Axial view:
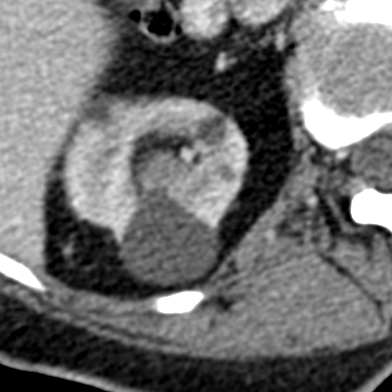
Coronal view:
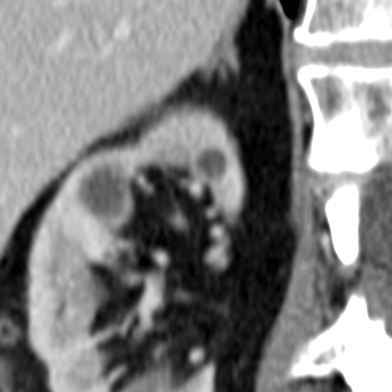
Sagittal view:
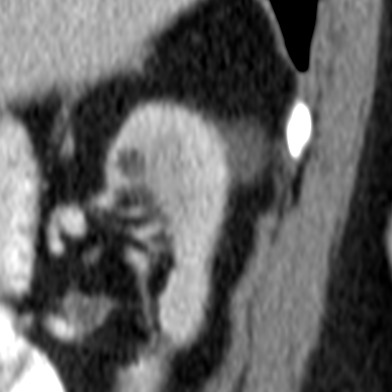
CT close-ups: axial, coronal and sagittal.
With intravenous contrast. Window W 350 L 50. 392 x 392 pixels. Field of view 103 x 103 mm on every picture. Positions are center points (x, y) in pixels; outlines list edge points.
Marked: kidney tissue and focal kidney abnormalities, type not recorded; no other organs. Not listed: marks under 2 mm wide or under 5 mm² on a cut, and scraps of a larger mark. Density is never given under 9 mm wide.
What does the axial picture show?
Right kidney tissue: outline (111, 97) (135, 97) (137, 99) (169, 97) (181, 99) (184, 102) (199, 102) (218, 112) (216, 117) (206, 120) (197, 132) (200, 139) (209, 145) (216, 145) (225, 136) (225, 123) (228, 120) (235, 125) (243, 141) (248, 144) (248, 170) (243, 175) (243, 187) (238, 190) (235, 198) (225, 208) (225, 213) (220, 216) (217, 229) (210, 229) (195, 219) (169, 196) (162, 186) (147, 189) (141, 195) (138, 201) (138, 211) (133, 216) (121, 245) (115, 245) (113, 234) (106, 227) (93, 224) (75, 211) (69, 201) (67, 190) (67, 153) (77, 128) (86, 117) (95, 120) (102, 127) (108, 125) (113, 120) (113, 112) (110, 108); the slice crosses its upper pole.
| Finding and side | Description | Size on this cut | Attenuation | Position |
|---|---|---|---|---|
| focal lesion, right kidney | anterolateral part | 11 x 9 mm | - | center (96, 106) |
| focal lesion, right kidney | posterior part | 27 x 26 mm | mean about 10 HU, close to water in density | center (170, 234) |
| focal lesion, right kidney | anteromedial part | 9 x 7 mm | - | center (212, 130) |
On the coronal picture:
Right kidney tissue: in two parts, outline (181, 115) (195, 115) (215, 121) (227, 135) (237, 157) (241, 178) (239, 202) (232, 212) (226, 212) (211, 188) (211, 180) (222, 170) (225, 163) (223, 156) (217, 150) (207, 150) (199, 159) (204, 182) (198, 182) (180, 172) (155, 167) (147, 168) (144, 176) (135, 178) (127, 185) (123, 184) (118, 173) (105, 168) (90, 175) (83, 187) (83, 195) (87, 203) (102, 217) (114, 215) (117, 211) (122, 212) (122, 223) (118, 233) (95, 266) (93, 283) (102, 349) (108, 370) (114, 377) (114, 382) (111, 391) (55, 391) (32, 343) (28, 298) (31, 262) (38, 233) (47, 216) (46, 209) (58, 196) (78, 162) (106, 146) (133, 138) (160, 121) and center (166, 376) (cut off by the picture's edge).
| Finding and side | Description | Size on this cut | Attenuation | Position |
|---|---|---|---|---|
| focal lesion, right kidney | - | 13 x 11 mm | - | center (103, 192) |
| focal lesion, right kidney | medial upper pole | 9 x 7 mm | - | center (211, 165) |
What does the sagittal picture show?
Right kidney tissue: in two parts, outline (157, 102) (174, 102) (196, 108) (208, 120) (214, 121) (228, 146) (230, 169) (229, 188) (212, 253) (208, 295) (202, 316) (192, 337) (176, 349) (169, 347) (163, 325) (164, 312) (161, 302) (175, 269) (173, 232) (164, 215) (150, 197) (134, 188) (144, 170) (143, 159) (139, 152) (127, 150) (119, 158) (122, 174) (131, 180) (131, 187) (105, 181) (108, 174) (110, 156) (123, 127) (137, 114) (139, 105) and center (142, 372).
| Finding and side | Description | Size on this cut | Attenuation | Position |
|---|---|---|---|---|
| focal lesion, right kidney | anterior upper pole | 8 x 6 mm | - | center (131, 165) |
| focal lesion, right kidney | posterior upper pole | 17 x 12 mm | - | center (247, 153) |
The focal lesion at center (212, 130) (axial), center (211, 165) (coronal) and center (131, 165) (sagittal) is one and the same: right kidney, anteromedial upper pole, 8 x 8 x 8 mm (transverse x AP x craniocaudal).